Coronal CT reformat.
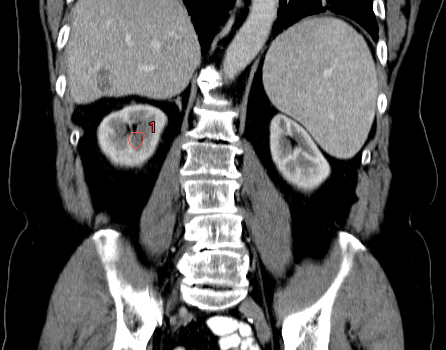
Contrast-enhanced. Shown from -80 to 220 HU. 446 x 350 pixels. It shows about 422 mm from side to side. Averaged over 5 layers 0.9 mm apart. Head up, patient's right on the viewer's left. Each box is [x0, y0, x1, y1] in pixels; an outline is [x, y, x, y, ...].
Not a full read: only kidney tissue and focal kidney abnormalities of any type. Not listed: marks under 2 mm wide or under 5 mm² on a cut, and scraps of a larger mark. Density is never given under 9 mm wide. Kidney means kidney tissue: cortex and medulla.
Right kidney [97, 101, 169, 168]. Left kidney tissue: [268, 111, 332, 193].
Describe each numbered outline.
1. The right kidney has a lesion of 14 mm, average density 45 HU, hypodense to the adjacent parenchyma (85 HU).